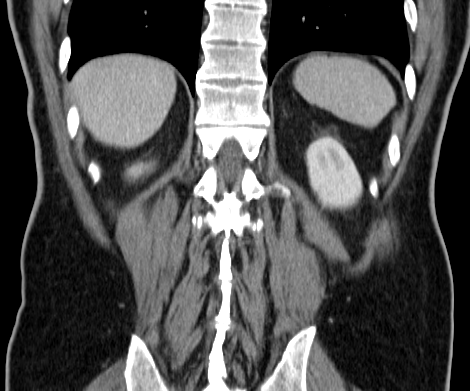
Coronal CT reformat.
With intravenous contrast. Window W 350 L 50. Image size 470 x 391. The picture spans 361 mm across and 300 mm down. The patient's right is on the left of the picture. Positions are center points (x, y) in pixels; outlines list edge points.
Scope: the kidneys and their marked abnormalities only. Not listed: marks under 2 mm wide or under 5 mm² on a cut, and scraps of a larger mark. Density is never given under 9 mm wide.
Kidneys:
The right renal parenchyma is at center (135, 171). Left kidney tissue: outline (323, 136) (334, 137) (338, 141) (340, 141) (352, 158) (361, 177) (363, 185) (361, 196) (356, 204) (347, 208) (329, 208) (324, 206) (311, 188) (309, 170) (307, 165) (307, 152) (310, 144) (319, 137).
No focal abnormality is marked in either kidney on this image.